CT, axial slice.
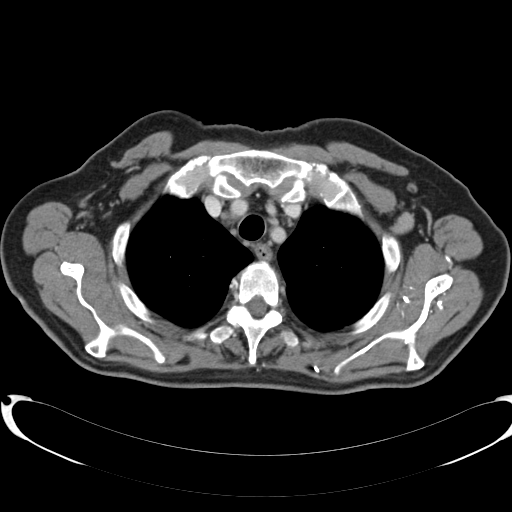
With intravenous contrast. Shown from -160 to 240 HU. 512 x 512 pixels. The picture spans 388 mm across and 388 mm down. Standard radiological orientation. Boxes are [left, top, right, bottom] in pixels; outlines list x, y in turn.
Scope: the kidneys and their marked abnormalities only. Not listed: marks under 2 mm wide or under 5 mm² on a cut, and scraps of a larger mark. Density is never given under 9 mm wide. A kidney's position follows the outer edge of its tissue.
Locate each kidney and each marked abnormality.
The slice lies above the level of the kidneys, by about 25 cm; no kidney tissue is cut.